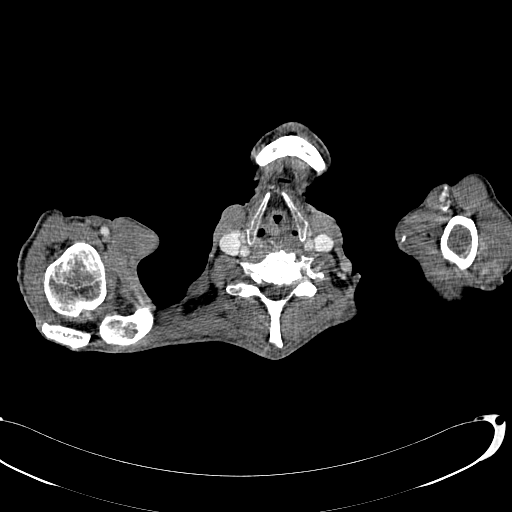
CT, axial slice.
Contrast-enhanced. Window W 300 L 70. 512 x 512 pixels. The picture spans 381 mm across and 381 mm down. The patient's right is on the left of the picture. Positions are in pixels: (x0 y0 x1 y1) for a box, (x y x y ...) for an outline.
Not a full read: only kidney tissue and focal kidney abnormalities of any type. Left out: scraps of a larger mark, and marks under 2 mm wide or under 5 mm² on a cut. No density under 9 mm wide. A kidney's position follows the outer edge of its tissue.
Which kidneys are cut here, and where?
The slice lies above the level of the kidney, by roughly 36 cm; no kidney tissue is cut.
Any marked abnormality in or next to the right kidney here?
No.
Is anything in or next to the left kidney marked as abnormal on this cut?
No.